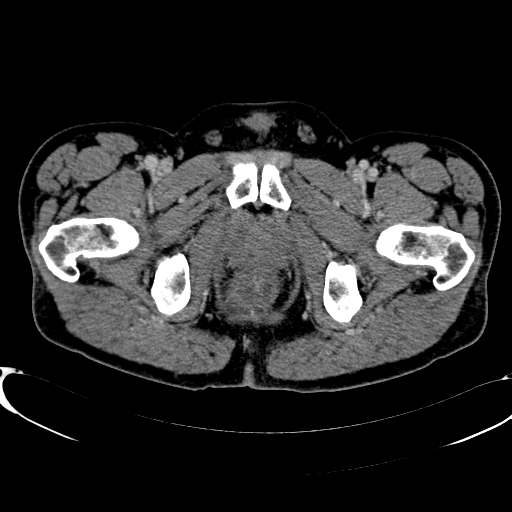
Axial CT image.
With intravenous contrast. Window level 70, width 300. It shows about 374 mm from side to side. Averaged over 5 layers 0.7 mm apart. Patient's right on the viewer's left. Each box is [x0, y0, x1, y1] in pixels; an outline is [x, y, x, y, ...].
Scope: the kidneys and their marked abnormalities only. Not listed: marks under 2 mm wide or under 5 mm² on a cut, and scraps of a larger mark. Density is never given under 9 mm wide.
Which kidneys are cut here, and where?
The slice lies below the level of the kidneys, by about 22 cm; no kidney tissue is cut.
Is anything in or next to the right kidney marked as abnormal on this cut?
No.
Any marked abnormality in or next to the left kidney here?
No.